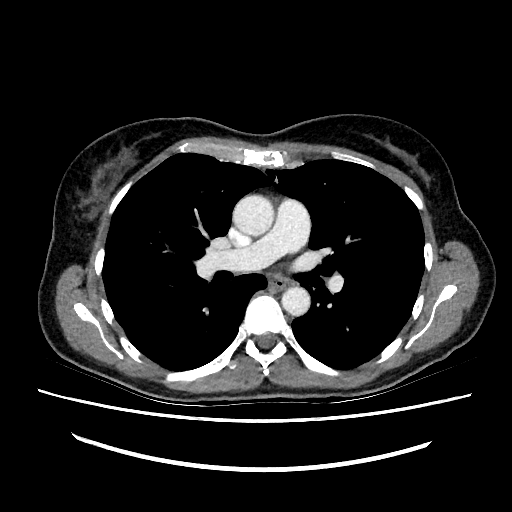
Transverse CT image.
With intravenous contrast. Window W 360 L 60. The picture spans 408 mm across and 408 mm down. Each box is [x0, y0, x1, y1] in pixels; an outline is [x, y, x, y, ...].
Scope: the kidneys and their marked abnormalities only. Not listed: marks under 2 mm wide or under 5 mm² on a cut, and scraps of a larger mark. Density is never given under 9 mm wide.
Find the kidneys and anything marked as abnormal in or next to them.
This slice is roughly 14 cm above the level of the kidneys and shows no kidney.